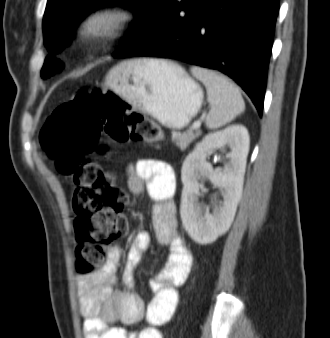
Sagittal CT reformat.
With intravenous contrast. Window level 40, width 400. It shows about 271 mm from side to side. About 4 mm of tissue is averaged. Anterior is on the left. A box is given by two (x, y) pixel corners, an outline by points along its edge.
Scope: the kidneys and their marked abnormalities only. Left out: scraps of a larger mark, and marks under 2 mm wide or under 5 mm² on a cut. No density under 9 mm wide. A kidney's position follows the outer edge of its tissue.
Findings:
Left kidney (178, 123)-(252, 247).
The left kidney shows no marked lesion here.